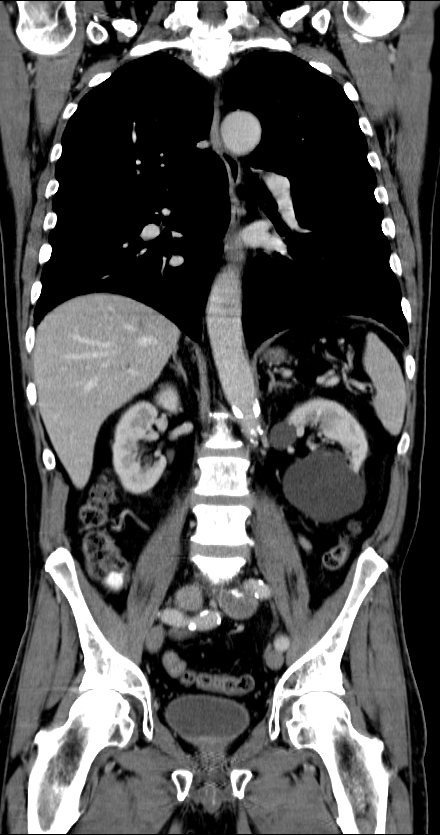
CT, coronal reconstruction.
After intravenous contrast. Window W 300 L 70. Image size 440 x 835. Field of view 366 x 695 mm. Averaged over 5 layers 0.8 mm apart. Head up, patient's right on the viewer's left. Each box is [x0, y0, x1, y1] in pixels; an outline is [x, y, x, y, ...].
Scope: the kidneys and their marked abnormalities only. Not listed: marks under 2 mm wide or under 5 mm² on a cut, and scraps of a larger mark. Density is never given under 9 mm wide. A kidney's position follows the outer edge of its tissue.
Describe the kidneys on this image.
Right kidney tissue: [110, 384, 181, 495]. Left kidney tissue: outline [316, 397, 321, 397, 341, 404, 354, 416, 363, 429, 366, 437, 367, 451, 358, 474, 348, 466, 346, 463, 347, 461, 343, 458, 345, 455, 344, 451, 340, 444, 338, 442, 330, 440, 326, 432, 318, 424, 300, 424, 294, 427, 291, 424, 286, 423, 287, 418, 296, 407].
[{"finding": "abnormality", "kidney": "left", "site": "medial part", "size": "26 mm", "density": "average density 15 HU, near water density, darker than the nearby kidney tissue (about 115 HU)", "location": "outline [280, 422, 292, 424, 297, 430, 297, 437, 295, 442, 292, 445, 290, 445, 284, 451, 277, 451, 268, 443, 268, 435, 271, 428, 274, 424]"},
{"finding": "abnormality", "kidney": "left", "size": "70 mm", "density": "mean about 5 HU, near water density", "location": "outline [320, 448, 326, 448, 331, 451, 336, 450, 340, 454, 344, 454, 344, 458, 347, 460, 346, 462, 348, 465, 366, 480, 367, 492, 363, 505, 354, 513, 331, 523, 314, 522, 297, 508, 294, 507, 287, 500, 283, 493, 283, 478, 286, 470, 290, 465, 294, 463, 298, 458, 304, 458, 306, 456, 309, 456, 311, 452]"}]